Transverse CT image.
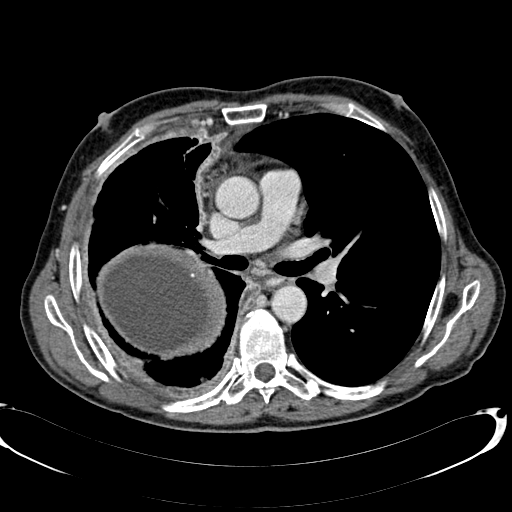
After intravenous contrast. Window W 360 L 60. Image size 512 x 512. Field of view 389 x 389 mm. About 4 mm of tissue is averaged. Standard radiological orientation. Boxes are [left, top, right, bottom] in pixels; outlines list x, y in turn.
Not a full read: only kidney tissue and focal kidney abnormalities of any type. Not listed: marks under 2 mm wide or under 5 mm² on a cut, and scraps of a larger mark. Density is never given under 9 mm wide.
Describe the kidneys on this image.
This slice is about 15 cm above the level of the kidney and shows no kidney.